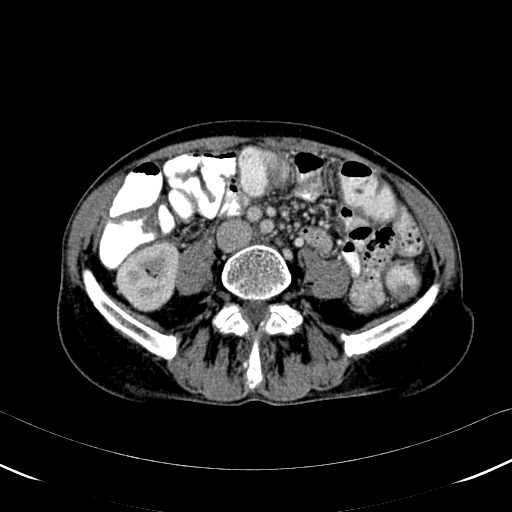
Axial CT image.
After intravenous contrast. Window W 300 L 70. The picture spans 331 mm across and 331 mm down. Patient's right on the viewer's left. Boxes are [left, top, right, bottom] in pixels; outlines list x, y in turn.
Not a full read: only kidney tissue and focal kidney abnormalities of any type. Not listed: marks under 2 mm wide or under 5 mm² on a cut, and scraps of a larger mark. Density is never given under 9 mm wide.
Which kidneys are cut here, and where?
Right kidney [114, 239, 181, 311], at the level of its lower pole. No left kidney on this image.
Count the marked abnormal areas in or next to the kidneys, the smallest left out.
None.
No focal abnormality is marked in the right kidney on this image.